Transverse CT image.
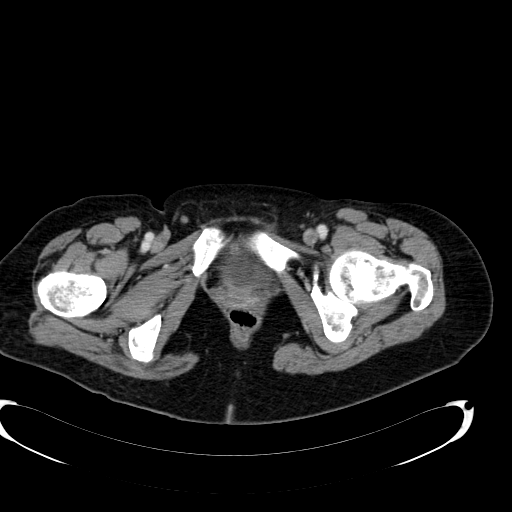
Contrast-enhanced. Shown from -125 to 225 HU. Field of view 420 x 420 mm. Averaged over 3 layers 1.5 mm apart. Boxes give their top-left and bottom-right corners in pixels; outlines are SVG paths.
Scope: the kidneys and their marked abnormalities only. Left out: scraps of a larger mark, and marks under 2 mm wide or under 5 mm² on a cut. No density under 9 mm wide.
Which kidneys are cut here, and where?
No kidney is on this slice, which lies about 21 cm below the level of the kidneys.
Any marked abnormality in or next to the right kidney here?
No.
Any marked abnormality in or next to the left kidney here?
No.